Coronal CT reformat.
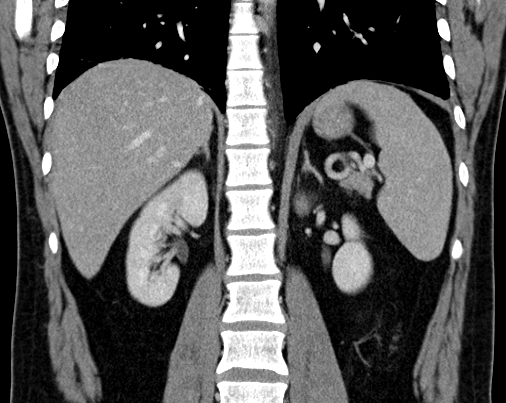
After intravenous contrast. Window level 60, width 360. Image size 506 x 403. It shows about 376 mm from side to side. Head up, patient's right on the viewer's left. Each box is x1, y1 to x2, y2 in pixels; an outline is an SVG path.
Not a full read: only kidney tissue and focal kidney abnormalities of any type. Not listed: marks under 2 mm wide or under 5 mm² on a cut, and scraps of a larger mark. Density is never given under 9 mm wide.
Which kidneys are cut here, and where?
Right kidney tissue: x1=125 y1=170 x2=210 y2=309. The left renal parenchyma is at x1=331 y1=212 x2=374 y2=294.
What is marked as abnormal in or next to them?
No focal abnormality is recorded in either kidney on this cut.